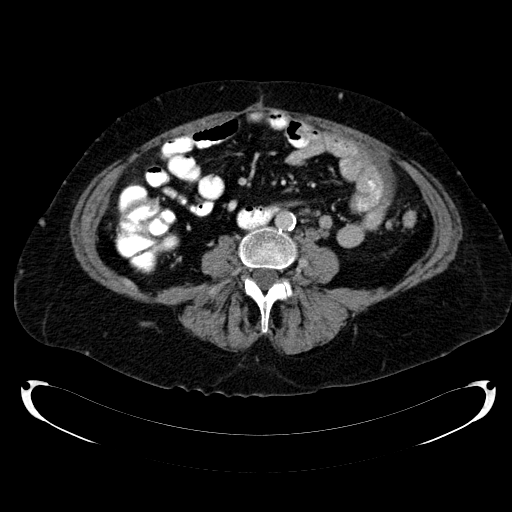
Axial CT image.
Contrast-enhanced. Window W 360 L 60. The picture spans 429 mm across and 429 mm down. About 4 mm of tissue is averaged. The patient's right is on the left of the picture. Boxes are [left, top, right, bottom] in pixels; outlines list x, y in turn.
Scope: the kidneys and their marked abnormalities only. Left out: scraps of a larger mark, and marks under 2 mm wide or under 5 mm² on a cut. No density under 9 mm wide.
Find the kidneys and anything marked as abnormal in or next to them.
No kidney is on this slice, which lies less than 3 cm below the level of the kidney.